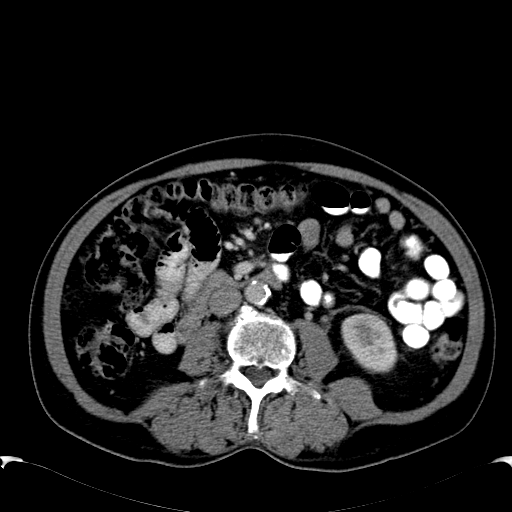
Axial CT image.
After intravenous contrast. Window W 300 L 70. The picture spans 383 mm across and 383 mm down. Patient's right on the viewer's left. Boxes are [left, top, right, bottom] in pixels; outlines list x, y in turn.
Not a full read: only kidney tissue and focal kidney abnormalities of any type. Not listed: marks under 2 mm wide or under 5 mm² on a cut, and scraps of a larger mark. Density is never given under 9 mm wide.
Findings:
The right kidney ends at about this level. The left renal parenchyma is at [339, 312, 398, 373]; the slice crosses its lower pole.
No focal abnormality is recorded in the left kidney on this cut.